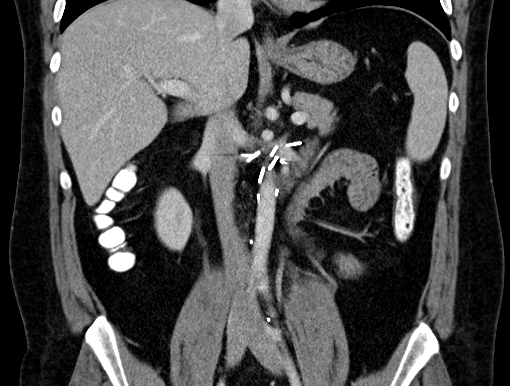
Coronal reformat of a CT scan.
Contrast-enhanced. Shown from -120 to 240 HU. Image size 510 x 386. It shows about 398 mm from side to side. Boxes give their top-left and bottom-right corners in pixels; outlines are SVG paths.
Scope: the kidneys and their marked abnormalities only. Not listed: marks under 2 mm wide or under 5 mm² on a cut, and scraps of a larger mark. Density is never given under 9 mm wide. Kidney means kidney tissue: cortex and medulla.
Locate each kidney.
Right kidney tissue: outline M169 189H176L181 194L189 205L193 218L189 237L184 247L179 251L171 250L162 242L158 234L157 223L155 220L159 200L163 193Z. No left kidney on this image.
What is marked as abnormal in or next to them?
No abnormality is recorded in the right kidney on this cut.